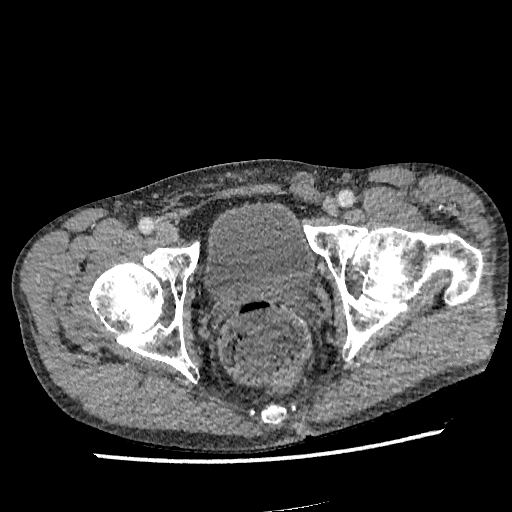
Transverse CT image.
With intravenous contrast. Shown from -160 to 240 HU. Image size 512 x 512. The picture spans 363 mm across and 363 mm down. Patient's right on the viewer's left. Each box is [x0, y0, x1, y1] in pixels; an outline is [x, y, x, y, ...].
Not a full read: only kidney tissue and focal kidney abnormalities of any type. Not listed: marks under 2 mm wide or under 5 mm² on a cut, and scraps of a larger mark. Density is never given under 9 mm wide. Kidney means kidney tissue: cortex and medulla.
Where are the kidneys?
The slice lies below the level of the kidneys, by roughly 15 cm; no kidney tissue is cut.
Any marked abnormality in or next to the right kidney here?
No.
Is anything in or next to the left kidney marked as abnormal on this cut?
No.